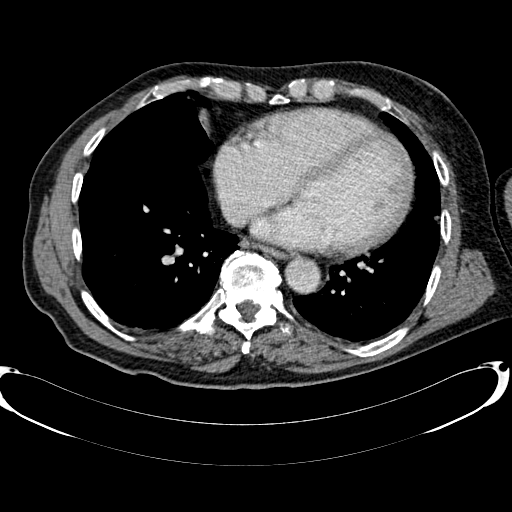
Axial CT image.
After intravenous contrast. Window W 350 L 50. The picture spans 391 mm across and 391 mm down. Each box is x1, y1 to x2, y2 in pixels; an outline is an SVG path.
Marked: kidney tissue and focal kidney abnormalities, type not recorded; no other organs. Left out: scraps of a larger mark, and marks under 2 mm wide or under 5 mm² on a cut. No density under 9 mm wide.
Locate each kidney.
The slice lies above the level of the kidneys, by roughly 9 cm; no kidney tissue is cut.
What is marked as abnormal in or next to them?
None.